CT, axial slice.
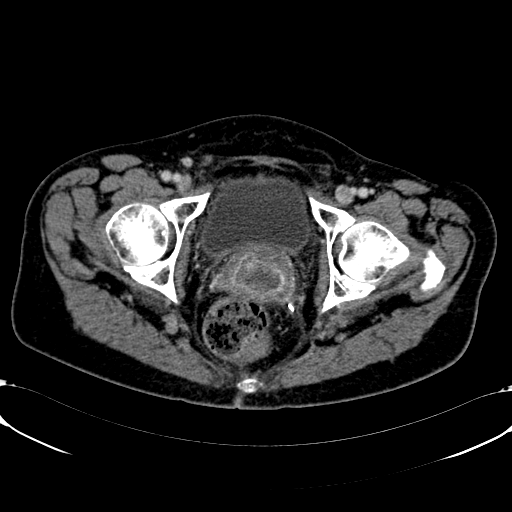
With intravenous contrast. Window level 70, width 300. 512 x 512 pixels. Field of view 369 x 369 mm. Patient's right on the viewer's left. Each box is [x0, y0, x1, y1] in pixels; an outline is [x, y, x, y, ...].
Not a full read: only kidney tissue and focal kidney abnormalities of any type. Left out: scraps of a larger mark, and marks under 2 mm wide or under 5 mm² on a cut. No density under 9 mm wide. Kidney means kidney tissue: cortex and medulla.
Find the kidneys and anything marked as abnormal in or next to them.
This slice is about 16 cm below the level of the kidneys and shows no kidney.